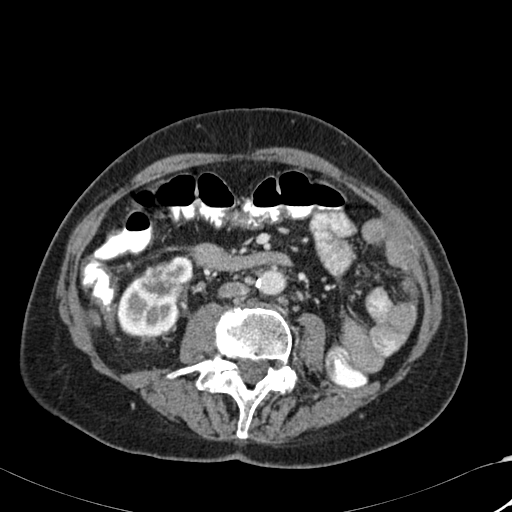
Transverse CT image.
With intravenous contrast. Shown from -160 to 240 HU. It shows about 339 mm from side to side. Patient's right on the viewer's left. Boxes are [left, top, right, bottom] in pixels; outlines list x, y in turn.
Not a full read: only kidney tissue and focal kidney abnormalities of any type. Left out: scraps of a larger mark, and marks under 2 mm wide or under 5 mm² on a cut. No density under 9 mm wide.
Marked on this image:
Right kidney tissue: [117, 255, 194, 339], cut through its lower third. No left kidney on this image.
The right kidney shows no marked abnormality here.